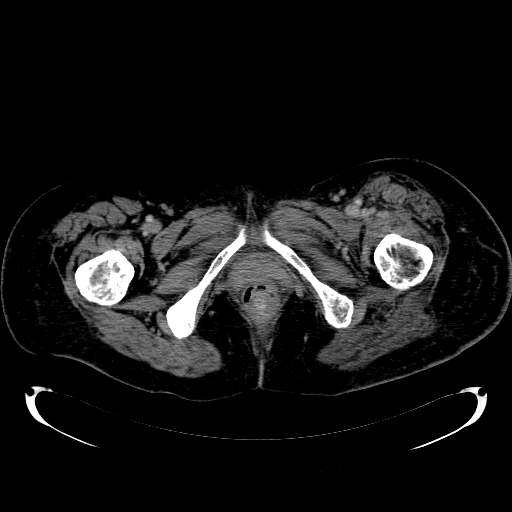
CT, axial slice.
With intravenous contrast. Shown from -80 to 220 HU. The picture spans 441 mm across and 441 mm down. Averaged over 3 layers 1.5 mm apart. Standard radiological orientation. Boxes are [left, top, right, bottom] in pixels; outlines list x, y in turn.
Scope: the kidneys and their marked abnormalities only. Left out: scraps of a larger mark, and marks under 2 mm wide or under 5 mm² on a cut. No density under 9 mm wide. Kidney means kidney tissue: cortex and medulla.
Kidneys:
No kidney is on this slice, which lies roughly 16 cm below the level of the kidneys.